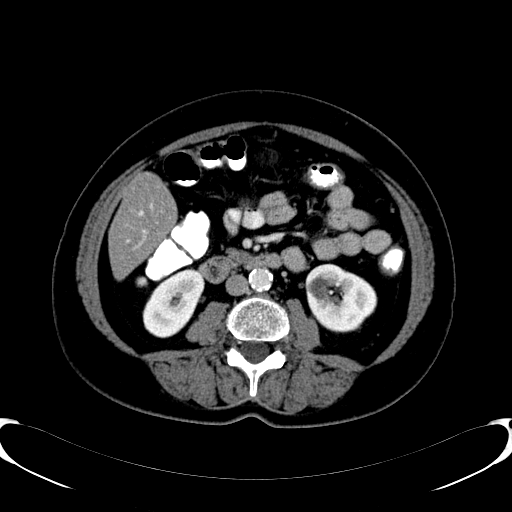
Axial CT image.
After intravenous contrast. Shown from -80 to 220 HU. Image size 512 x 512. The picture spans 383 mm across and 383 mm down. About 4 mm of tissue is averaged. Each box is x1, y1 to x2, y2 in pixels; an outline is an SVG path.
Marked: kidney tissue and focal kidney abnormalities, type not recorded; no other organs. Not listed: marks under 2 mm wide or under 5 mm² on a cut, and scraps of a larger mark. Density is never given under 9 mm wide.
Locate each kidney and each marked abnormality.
Right kidney x1=141 y1=268 x2=206 y2=339; the slice crosses its lower third. Left kidney tissue: outline M323 264L336 265L340 267L342 270L368 282L378 296L377 305L373 313L357 328L347 332L332 331L322 325L312 313L307 299V288L310 292L317 297H321L325 293L326 289L329 291V294L337 301H339L344 297V291L341 287L332 286L329 288L323 279L316 278L309 284L308 287L306 286L307 276L310 271L316 266Z; the slice crosses its lower third.
The left kidney has a focal lesion of 1.5 x 1.4 cm, anteromedial part, at x1=307 y1=277 x2=328 y2=298; mean about 30 HU, hypodense to the adjacent parenchyma (130 HU).
No focal lesion is recorded in the right kidney on this cut.